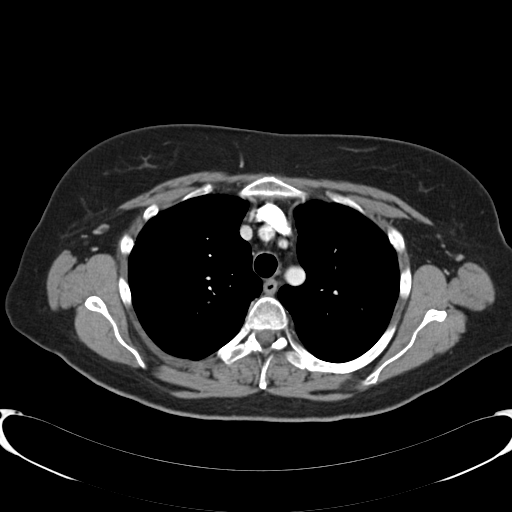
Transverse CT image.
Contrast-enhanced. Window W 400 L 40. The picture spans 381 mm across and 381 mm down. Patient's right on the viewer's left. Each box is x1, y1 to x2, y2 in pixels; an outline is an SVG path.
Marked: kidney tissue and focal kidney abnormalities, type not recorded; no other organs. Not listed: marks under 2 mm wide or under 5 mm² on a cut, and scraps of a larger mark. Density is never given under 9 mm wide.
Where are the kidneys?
This slice is roughly 22 cm above the level of the kidneys and shows no kidney.
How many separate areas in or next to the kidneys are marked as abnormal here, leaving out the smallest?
None.